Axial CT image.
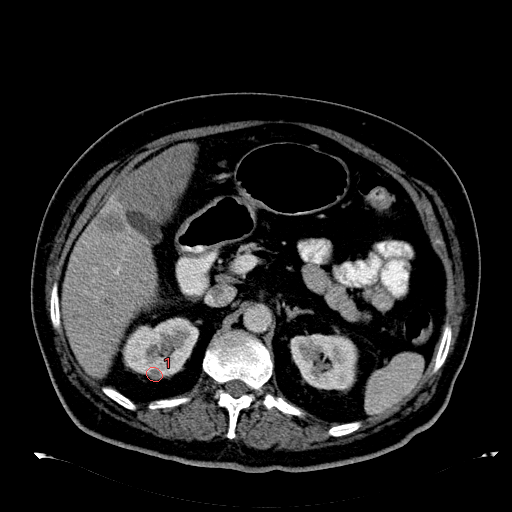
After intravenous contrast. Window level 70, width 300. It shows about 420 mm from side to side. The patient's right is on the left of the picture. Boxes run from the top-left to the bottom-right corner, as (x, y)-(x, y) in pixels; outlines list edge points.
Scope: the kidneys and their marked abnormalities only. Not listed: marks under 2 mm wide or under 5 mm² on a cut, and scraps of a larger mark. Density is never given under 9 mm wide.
Right kidney tissue: outline (174, 318) (187, 319) (198, 329) (199, 332) (199, 338) (197, 339) (196, 344) (193, 350) (191, 351) (188, 360) (183, 365) (182, 369) (165, 378) (161, 378) (160, 373) (155, 369) (151, 369) (147, 375) (135, 372) (131, 368) (129, 368) (126, 364) (126, 361) (124, 360) (124, 349) (126, 348) (128, 339) (135, 330) (137, 330) (140, 327) (154, 328) (158, 324), at the level of its upper third. Left kidney (288, 332)-(359, 392); the slice crosses its upper third.
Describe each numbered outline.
1. The right kidney has a focal abnormality of 11 x 9 mm, posterior part.